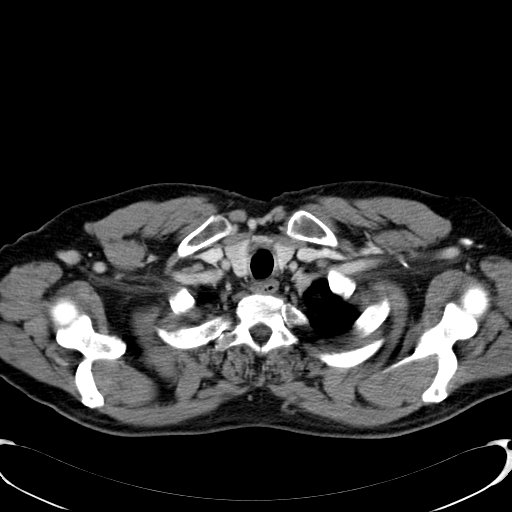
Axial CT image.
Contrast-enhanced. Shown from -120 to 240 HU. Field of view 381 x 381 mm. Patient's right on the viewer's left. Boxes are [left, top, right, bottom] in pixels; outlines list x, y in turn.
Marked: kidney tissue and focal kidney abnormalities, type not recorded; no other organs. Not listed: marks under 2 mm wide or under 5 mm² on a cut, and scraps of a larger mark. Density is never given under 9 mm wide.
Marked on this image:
The slice lies above the level of the kidneys, by about 28 cm; no kidney tissue is cut.